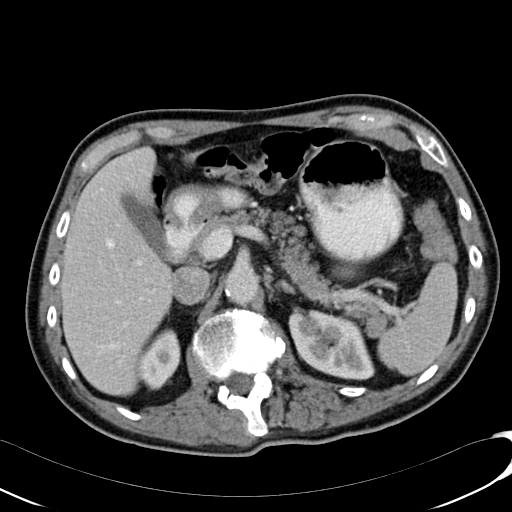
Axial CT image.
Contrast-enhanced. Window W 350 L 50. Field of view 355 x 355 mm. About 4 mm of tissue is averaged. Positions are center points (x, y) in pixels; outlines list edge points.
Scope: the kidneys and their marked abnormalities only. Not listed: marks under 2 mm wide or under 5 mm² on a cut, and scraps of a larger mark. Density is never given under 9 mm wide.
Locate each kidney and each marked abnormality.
Right kidney tissue: outline (166, 332) (172, 332) (176, 338) (180, 349) (179, 364) (178, 362) (177, 366) (161, 385) (152, 387) (145, 382) (141, 372) (142, 359) (150, 347), cut through its upper pole. Left kidney tissue: outline (311, 310) (321, 312) (327, 317) (328, 316) (341, 320) (350, 321) (359, 329) (364, 347) (372, 362) (373, 374) (369, 378) (356, 379) (351, 377) (338, 377) (330, 375) (327, 374) (325, 371) (317, 370) (311, 367) (299, 356) (294, 340) (291, 335) (289, 318) (291, 318) (295, 314) (302, 314) (307, 317).
No focal abnormality is recorded in either kidney on this cut.